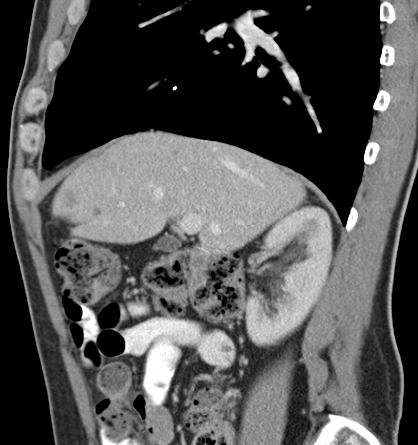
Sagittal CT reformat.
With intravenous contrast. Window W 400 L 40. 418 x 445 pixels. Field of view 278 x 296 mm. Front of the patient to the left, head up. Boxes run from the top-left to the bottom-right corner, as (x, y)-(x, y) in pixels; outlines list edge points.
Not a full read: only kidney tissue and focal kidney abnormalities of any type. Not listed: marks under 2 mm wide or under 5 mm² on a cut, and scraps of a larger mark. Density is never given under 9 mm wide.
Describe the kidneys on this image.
Right kidney tissue: (244, 204)-(334, 347).
No focal abnormality is marked in the right kidney on this image.